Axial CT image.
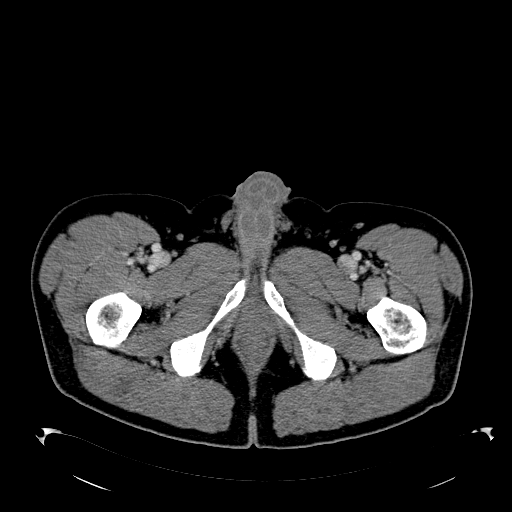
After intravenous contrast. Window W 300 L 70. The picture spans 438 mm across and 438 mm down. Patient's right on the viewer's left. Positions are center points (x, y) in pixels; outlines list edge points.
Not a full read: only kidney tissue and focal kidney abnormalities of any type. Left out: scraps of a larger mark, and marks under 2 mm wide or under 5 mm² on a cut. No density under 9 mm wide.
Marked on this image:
This slice is roughly 21 cm below the level of the kidneys and shows no kidney.